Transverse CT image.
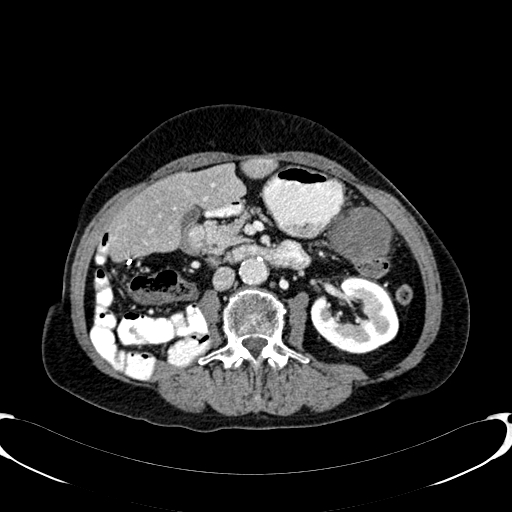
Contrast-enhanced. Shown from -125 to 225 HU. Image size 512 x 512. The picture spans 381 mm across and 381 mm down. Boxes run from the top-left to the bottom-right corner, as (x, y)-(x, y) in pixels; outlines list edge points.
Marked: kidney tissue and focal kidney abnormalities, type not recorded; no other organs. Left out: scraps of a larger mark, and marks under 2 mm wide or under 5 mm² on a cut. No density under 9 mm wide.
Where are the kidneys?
The right kidney is absent. Left kidney tissue: outline (348, 278) (363, 278) (364, 280) (371, 281) (379, 285) (390, 297) (392, 305) (395, 309) (396, 316) (398, 317) (398, 332) (396, 333) (394, 339) (392, 339) (386, 344) (381, 345) (378, 348) (373, 349) (372, 351) (363, 353) (344, 351) (343, 349) (336, 347) (330, 341) (325, 339) (317, 331) (313, 324) (311, 314) (312, 306) (314, 301) (321, 297) (324, 297) (327, 300) (332, 315) (335, 316) (342, 324) (348, 323) (355, 325) (356, 320) (365, 321) (367, 319) (367, 317) (364, 314) (363, 306) (358, 301) (351, 300) (341, 288) (341, 284); the slice crosses its middle third.
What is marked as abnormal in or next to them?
No focal abnormality is marked in the left kidney on this image.